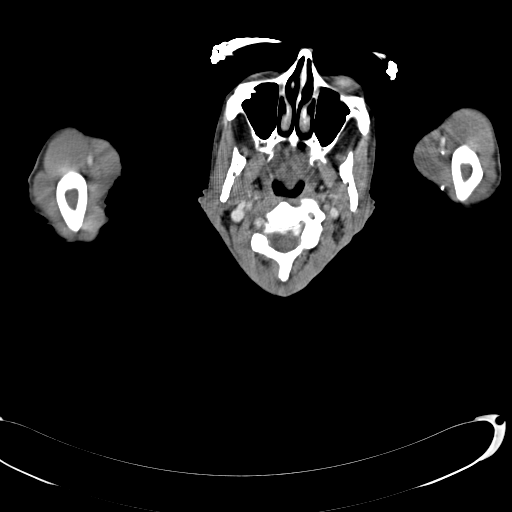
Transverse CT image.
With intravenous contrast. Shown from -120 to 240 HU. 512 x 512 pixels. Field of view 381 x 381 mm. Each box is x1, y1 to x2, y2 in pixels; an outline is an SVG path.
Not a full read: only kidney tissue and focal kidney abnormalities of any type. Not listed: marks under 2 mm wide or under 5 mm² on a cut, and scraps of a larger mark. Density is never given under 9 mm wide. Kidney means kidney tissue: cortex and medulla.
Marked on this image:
The slice lies above the level of the kidney, by roughly 42 cm; no kidney tissue is cut.